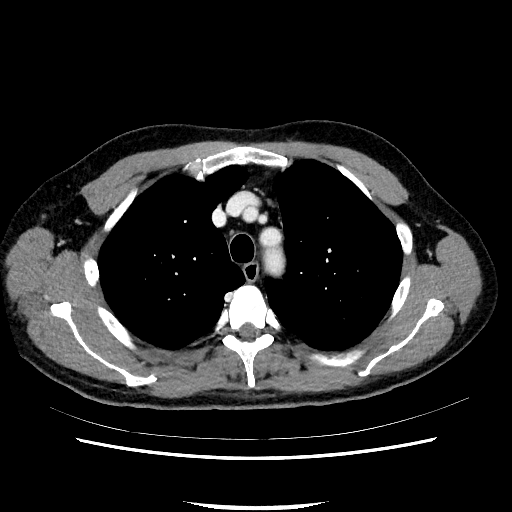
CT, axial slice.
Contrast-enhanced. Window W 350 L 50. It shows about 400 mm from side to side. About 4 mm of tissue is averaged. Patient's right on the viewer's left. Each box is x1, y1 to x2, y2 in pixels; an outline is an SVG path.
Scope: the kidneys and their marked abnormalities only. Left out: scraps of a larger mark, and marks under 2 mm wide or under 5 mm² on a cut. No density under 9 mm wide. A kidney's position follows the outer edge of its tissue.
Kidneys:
No kidney is on this slice, which lies roughly 21 cm above the level of the kidneys.